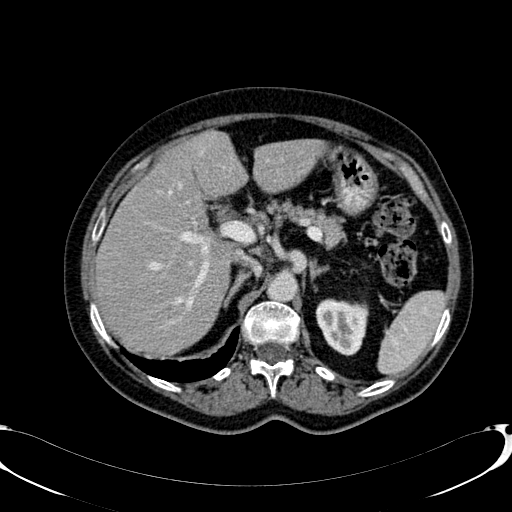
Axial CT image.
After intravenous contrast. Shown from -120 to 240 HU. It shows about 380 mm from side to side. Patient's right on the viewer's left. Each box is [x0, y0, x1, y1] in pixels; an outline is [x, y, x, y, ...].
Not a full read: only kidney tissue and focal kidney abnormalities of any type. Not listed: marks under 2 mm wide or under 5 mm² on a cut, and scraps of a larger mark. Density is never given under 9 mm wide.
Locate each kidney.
No right kidney on this image. Left kidney [314, 297, 370, 358], cut through its upper pole.
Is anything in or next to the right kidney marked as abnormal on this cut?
No.
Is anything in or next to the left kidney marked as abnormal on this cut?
No. No focal abnormality is recorded in the left kidney on this cut.